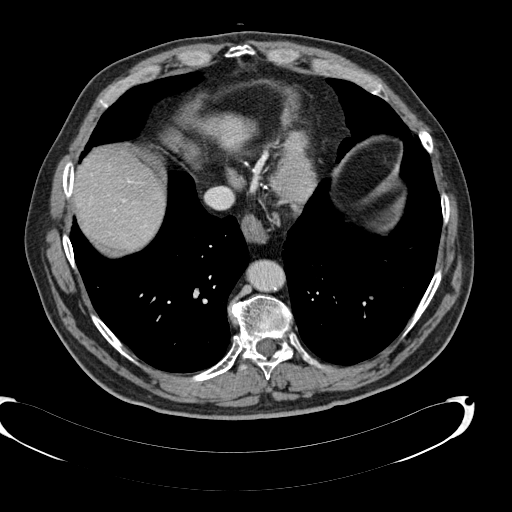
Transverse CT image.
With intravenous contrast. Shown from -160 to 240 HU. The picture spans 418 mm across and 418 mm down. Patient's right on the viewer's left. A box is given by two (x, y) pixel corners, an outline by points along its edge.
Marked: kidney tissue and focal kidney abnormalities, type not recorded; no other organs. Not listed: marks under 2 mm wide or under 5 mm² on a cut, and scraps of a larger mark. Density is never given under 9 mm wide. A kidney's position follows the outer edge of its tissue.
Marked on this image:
This slice is roughly 8 cm above the level of the kidneys and shows no kidney.